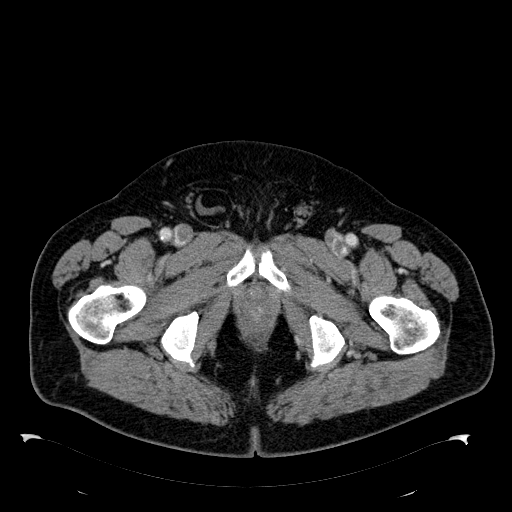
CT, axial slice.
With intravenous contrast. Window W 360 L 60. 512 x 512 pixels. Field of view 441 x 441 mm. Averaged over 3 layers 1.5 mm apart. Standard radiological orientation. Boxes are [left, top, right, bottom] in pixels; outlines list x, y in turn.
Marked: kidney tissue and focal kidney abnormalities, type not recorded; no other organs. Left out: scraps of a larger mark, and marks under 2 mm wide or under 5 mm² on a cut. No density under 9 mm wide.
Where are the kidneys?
This slice is about 22 cm below the level of the kidneys and shows no kidney.
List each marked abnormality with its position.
None.